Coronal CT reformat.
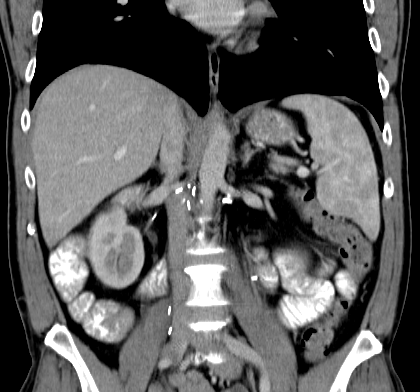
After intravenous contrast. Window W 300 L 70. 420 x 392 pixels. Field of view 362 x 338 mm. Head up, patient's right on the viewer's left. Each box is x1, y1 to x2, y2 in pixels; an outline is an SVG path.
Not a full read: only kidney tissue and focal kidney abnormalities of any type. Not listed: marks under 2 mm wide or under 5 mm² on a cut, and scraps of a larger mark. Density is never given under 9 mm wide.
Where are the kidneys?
Right kidney tissue: x1=86 y1=205 x2=146 y2=291. The left kidney is not seen on this cut.
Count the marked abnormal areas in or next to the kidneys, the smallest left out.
None to list on this cut.